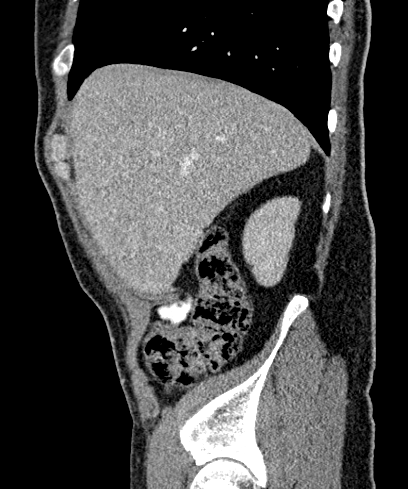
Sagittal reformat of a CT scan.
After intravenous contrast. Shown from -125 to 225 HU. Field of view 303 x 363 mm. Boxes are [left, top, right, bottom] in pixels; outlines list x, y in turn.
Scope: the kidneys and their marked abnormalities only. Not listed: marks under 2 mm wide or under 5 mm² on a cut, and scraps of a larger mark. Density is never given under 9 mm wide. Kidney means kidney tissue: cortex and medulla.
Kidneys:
Right kidney [242, 197, 302, 288].
No focal abnormality is marked in the right kidney on this image.